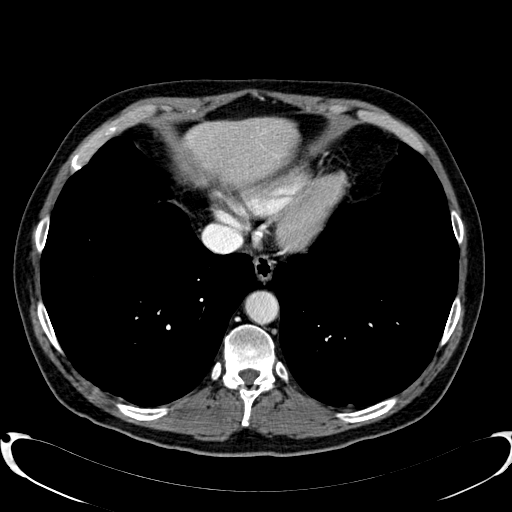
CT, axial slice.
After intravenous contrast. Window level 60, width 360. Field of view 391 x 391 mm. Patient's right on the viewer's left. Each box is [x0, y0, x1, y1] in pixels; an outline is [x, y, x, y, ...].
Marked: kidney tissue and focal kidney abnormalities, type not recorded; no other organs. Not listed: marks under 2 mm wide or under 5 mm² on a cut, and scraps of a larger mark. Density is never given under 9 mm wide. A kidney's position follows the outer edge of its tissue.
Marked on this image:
No kidney is on this slice, which lies roughly 8 cm above the level of the kidney.